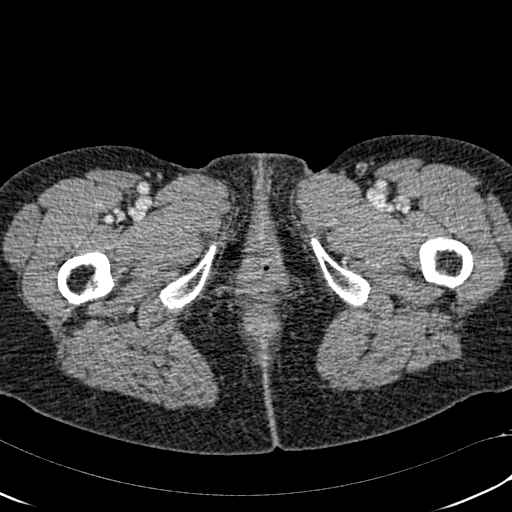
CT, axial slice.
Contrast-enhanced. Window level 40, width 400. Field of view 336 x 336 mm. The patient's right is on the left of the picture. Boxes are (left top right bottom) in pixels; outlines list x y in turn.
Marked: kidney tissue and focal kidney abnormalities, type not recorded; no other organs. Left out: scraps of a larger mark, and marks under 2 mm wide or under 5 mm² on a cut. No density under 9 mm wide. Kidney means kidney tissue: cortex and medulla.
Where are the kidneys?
No kidney is on this slice, which lies roughly 22 cm below the level of the kidneys.
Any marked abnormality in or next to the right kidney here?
No.
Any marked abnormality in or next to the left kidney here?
No.